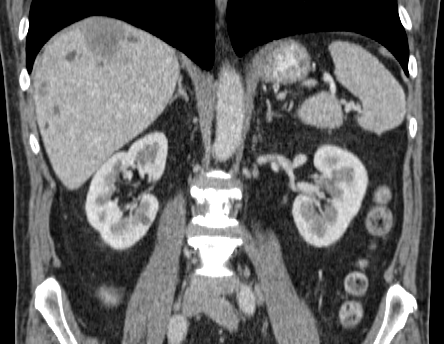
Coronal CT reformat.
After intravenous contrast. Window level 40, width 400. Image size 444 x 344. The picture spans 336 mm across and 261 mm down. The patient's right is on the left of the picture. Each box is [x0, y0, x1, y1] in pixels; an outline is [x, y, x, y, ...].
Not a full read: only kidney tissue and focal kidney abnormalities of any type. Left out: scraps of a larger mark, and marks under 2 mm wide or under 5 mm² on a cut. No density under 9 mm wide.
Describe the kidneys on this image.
The right renal parenchyma is at [84, 131, 170, 253]. Left kidney [290, 143, 370, 249].
[{"finding": "lesion", "kidney": "right", "site": "medial part", "size": "8 x 6 mm", "location": "[139, 213, 151, 225]"}]